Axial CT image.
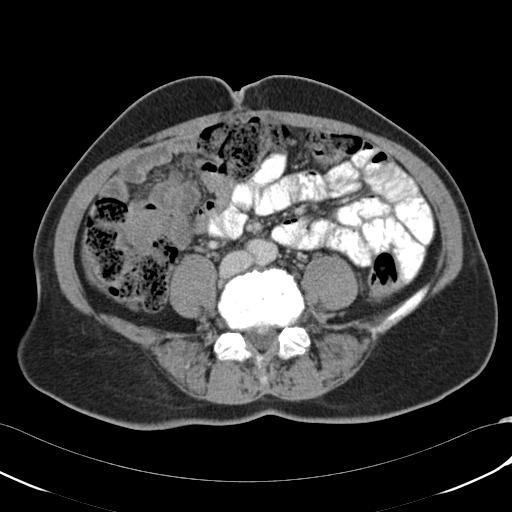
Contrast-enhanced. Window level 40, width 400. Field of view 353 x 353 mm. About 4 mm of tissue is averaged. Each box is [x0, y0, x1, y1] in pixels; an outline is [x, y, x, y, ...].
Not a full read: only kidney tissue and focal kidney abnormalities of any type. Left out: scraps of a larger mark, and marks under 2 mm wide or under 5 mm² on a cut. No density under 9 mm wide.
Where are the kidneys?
The slice lies below the level of the kidneys, by less than 3 cm; no kidney tissue is cut.
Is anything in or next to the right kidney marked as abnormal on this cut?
No.
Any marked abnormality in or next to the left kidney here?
No.